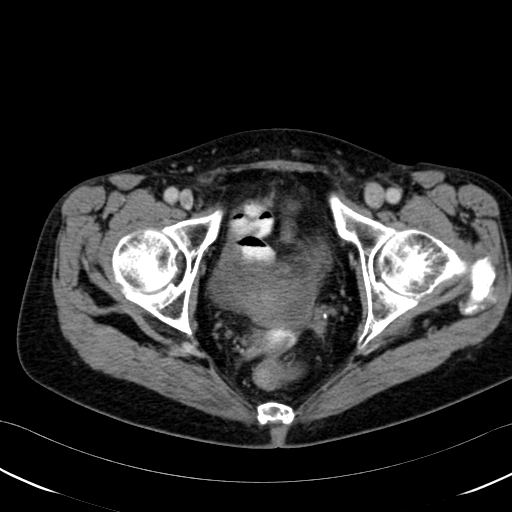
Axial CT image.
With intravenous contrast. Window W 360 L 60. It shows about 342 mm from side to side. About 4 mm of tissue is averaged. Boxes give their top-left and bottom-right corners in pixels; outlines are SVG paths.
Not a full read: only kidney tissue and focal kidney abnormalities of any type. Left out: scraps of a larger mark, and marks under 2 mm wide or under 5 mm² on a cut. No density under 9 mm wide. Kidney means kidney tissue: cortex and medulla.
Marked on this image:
The slice lies below the level of the kidneys, by roughly 13 cm; no kidney tissue is cut.